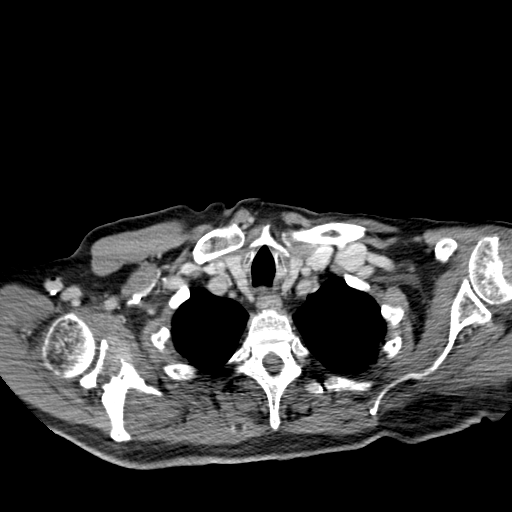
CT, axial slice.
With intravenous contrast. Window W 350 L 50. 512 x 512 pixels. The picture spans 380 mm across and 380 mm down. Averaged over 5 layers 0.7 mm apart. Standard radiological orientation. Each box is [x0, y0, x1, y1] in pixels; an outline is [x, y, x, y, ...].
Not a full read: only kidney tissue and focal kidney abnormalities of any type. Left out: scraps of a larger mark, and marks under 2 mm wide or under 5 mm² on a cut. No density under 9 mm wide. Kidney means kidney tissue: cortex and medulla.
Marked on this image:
The slice lies above the level of the kidney, by about 25 cm; no kidney tissue is cut.